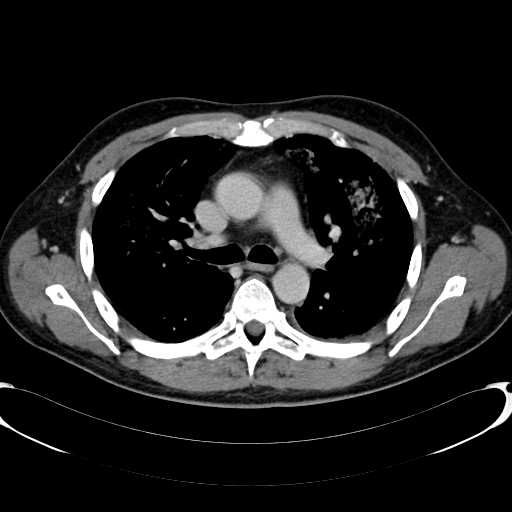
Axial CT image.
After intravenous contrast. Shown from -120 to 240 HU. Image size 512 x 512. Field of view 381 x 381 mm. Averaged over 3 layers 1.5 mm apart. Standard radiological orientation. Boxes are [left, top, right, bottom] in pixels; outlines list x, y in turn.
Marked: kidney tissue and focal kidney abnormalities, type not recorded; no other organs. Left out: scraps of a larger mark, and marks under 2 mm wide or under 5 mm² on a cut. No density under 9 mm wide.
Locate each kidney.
The slice lies above the level of the kidneys, by about 15 cm; no kidney tissue is cut.
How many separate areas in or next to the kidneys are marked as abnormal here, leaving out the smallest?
None.